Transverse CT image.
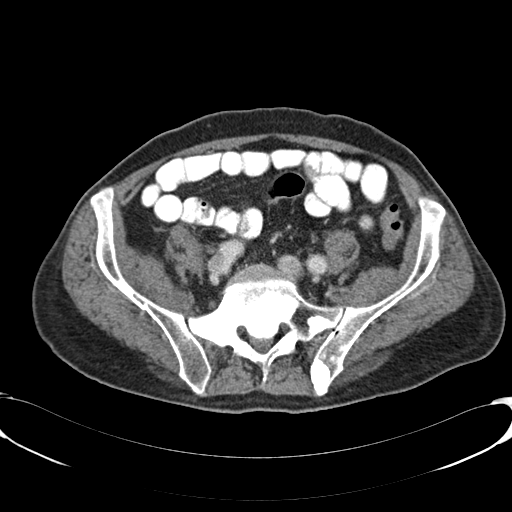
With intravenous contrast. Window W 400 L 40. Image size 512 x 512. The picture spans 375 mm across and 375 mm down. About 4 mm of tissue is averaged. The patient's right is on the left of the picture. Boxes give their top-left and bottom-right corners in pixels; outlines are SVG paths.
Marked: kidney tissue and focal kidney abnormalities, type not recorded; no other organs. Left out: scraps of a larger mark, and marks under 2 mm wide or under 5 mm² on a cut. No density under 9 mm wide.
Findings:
The slice lies below the level of the kidneys, by roughly 8 cm; no kidney tissue is cut.